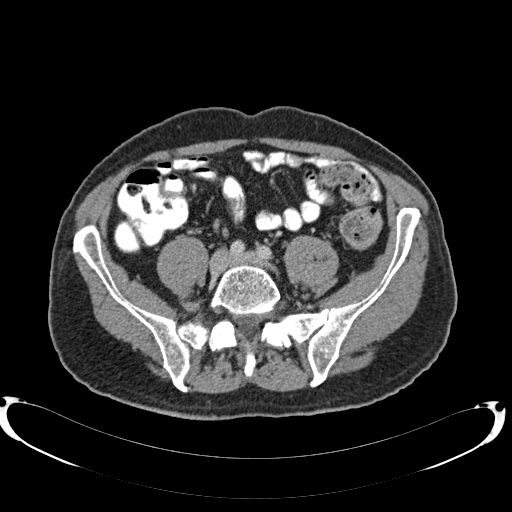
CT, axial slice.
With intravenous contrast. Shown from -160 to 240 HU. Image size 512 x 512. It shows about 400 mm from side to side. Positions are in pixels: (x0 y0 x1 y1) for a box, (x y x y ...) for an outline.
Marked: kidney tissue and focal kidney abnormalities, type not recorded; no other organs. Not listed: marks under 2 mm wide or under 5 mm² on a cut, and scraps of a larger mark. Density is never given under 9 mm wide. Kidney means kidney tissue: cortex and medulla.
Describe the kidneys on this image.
No kidney is on this slice, which lies roughly 6 cm below the level of the kidneys.